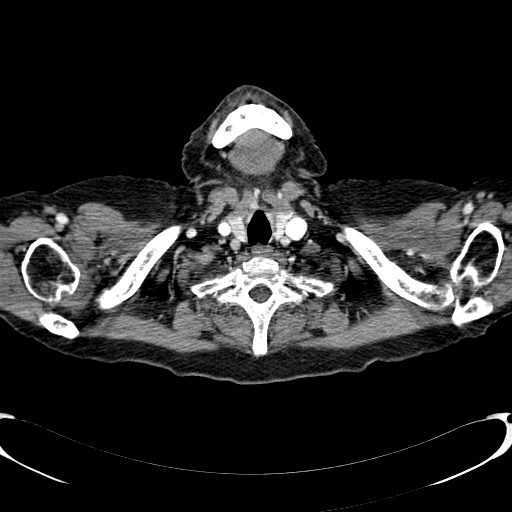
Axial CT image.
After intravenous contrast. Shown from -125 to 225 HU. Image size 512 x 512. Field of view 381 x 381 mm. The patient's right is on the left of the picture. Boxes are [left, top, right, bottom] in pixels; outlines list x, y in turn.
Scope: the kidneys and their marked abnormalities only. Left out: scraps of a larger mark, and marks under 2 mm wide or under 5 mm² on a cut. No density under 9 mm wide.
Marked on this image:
This slice is about 27 cm above the level of the kidney and shows no kidney.